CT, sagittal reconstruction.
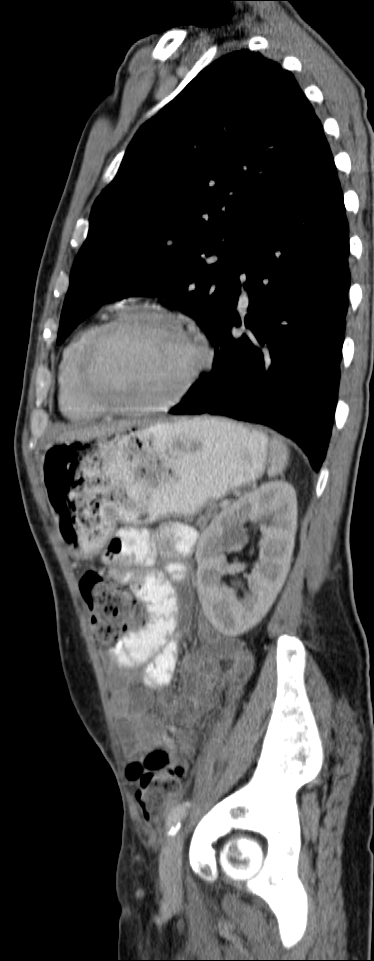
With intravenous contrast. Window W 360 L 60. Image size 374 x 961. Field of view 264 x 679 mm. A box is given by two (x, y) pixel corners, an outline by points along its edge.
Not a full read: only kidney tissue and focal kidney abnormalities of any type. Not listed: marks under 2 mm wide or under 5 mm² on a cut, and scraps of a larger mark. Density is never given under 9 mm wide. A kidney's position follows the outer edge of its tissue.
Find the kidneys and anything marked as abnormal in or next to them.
Left kidney (193, 478)-(299, 638).
15 x 14 mm focal abnormality of the left kidney, anterior mid portion, at (223, 525)-(244, 544); average density 40 HU, darker than the nearby kidney tissue (about 65 HU).